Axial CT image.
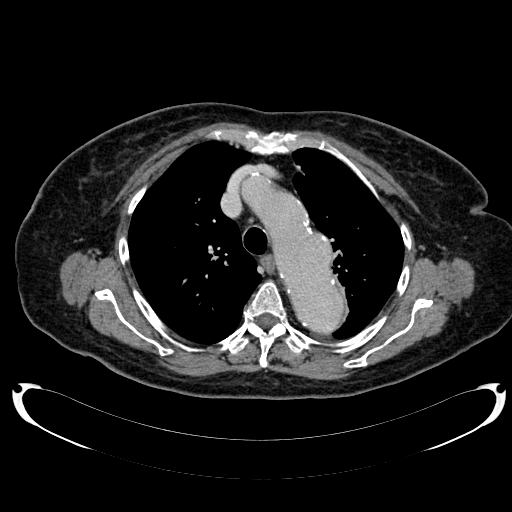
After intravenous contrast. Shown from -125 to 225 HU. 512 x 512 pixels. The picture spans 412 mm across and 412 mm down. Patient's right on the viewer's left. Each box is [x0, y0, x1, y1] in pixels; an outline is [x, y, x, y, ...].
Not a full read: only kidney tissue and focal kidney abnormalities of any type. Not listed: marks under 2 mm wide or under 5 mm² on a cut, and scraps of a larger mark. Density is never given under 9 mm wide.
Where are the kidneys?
No kidney is on this slice, which lies about 19 cm above the level of the kidneys.
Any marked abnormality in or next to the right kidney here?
No.
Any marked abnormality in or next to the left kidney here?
No.